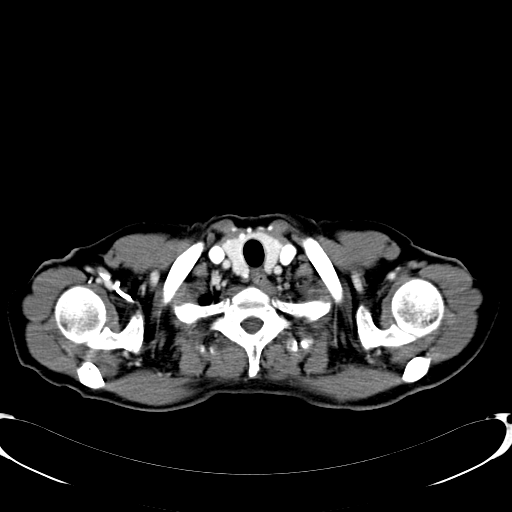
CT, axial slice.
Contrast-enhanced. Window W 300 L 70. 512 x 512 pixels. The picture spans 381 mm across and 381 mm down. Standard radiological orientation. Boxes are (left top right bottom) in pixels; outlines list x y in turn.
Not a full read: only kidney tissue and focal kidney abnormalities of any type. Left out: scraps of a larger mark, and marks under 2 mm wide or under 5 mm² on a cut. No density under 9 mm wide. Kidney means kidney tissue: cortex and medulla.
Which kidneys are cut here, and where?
This slice is roughly 27 cm above the level of the kidneys and shows no kidney.
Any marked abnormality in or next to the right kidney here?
No.
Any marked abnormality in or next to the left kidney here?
No.